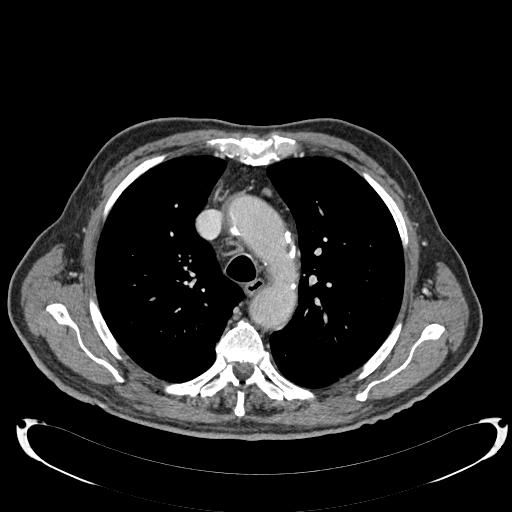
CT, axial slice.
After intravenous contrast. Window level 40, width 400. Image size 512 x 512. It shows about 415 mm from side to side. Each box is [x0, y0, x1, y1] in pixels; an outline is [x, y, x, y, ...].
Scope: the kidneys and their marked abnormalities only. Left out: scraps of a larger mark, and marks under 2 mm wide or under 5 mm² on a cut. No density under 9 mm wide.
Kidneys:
The slice lies above the level of the kidneys, by roughly 23 cm; no kidney tissue is cut.